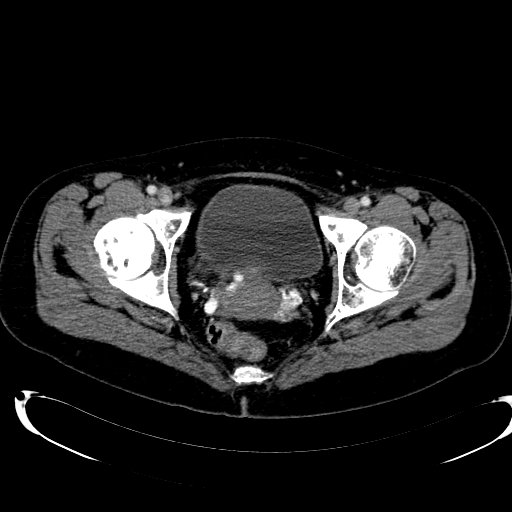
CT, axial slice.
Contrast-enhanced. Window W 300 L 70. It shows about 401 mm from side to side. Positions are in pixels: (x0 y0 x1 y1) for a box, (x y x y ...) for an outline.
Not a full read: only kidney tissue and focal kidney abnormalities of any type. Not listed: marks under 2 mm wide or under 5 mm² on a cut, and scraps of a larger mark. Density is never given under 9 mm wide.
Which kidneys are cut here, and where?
This slice is about 13 cm below the level of the kidneys and shows no kidney.
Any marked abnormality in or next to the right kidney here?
No.
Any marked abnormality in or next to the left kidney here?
No.